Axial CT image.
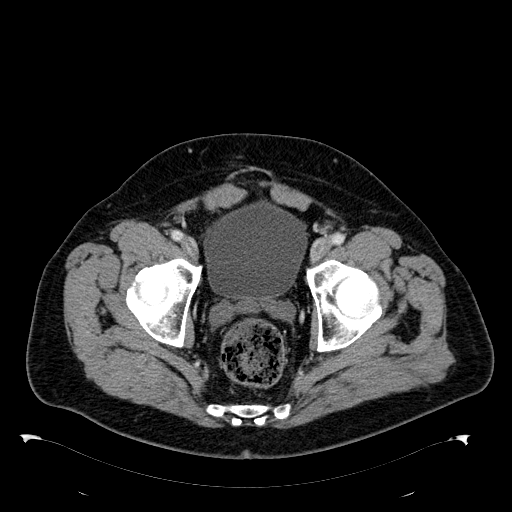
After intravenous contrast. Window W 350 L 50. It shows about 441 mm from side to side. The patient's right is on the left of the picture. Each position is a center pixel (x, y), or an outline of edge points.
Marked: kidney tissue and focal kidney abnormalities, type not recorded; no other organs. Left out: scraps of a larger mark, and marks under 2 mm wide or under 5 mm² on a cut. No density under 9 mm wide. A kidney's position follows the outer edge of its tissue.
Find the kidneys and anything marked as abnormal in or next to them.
No kidney is on this slice, which lies about 16 cm below the level of the kidneys.